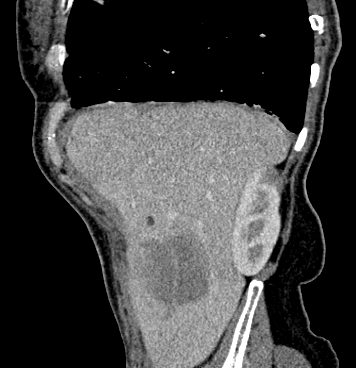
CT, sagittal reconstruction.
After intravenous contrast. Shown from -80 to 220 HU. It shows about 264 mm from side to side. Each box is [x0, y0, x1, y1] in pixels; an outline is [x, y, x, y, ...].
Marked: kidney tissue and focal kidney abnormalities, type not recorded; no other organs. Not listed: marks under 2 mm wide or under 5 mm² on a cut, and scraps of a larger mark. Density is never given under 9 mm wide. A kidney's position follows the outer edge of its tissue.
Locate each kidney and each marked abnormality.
Right kidney tissue: outline [264, 168, 268, 169, 266, 182, 270, 186, 276, 187, 278, 190, 282, 191, 279, 237, 276, 240, 271, 256, 263, 269, 255, 275, 247, 276, 233, 262, 233, 228, 235, 225, 237, 211, 241, 202, 242, 193, 247, 182, 252, 175, 258, 170].
1.9 x 1.4 cm lesion of the right kidney, posterior part, at [264, 166, 287, 192]; attenuation near 60 HU, lower than the kidney tissue beside it (about 125 HU).